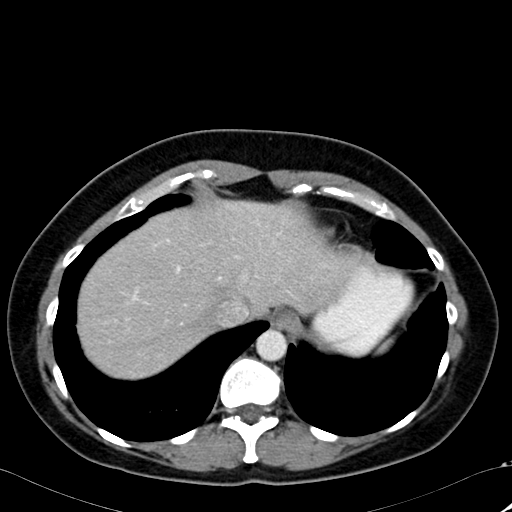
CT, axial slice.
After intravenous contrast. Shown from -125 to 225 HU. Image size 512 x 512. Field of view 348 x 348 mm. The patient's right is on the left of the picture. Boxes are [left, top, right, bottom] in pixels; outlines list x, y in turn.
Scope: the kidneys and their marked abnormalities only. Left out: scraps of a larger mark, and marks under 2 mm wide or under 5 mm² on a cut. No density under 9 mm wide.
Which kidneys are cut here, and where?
No kidney is on this slice, which lies less than 3 cm above the level of the kidneys.
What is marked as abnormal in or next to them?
None.